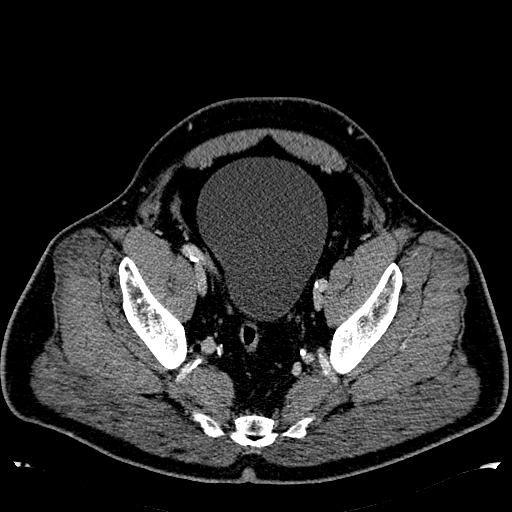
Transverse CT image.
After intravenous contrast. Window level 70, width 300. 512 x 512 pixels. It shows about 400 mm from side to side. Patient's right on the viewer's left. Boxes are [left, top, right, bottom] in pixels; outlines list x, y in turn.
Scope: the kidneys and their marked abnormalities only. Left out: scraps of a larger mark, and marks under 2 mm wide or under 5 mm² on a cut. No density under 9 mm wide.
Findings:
The slice lies below the level of the kidneys, by roughly 13 cm; no kidney tissue is cut.